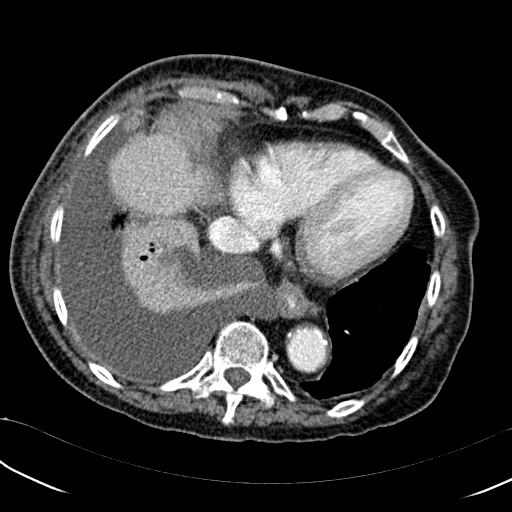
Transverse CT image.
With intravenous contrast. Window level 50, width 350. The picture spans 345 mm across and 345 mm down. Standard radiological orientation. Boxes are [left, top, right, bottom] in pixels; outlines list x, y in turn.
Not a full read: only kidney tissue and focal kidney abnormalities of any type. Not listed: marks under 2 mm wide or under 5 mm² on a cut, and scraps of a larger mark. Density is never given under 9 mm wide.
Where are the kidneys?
The slice lies above the level of the kidney, by roughly 4 cm; no kidney tissue is cut.
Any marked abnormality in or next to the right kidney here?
No.
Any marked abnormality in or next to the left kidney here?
No.